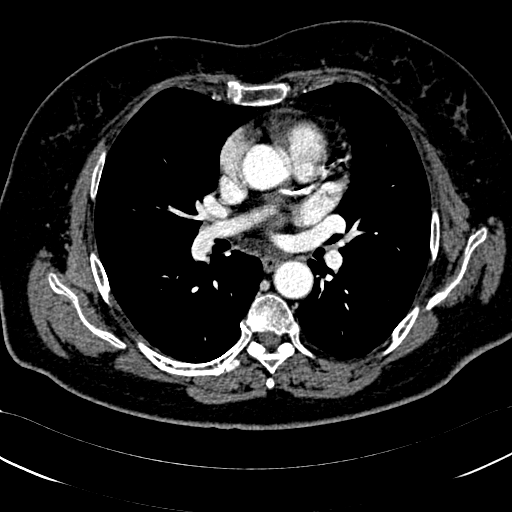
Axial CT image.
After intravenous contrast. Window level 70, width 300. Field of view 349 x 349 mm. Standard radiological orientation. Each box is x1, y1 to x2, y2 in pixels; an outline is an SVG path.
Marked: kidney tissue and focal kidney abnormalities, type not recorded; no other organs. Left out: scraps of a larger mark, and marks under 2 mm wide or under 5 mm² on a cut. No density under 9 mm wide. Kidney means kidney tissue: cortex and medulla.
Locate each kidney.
This slice is about 10 cm above the level of the kidneys and shows no kidney.
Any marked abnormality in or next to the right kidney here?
No.
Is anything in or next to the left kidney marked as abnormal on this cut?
No.